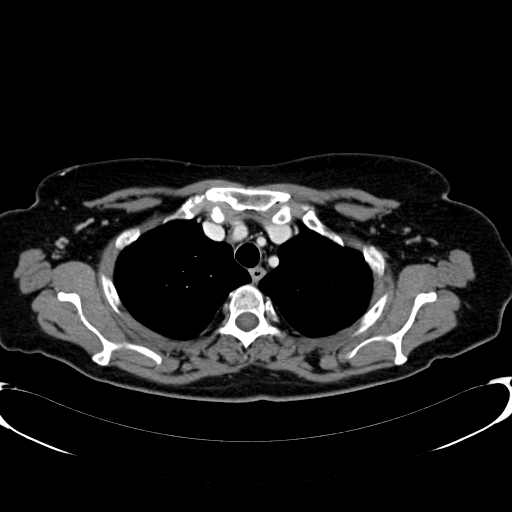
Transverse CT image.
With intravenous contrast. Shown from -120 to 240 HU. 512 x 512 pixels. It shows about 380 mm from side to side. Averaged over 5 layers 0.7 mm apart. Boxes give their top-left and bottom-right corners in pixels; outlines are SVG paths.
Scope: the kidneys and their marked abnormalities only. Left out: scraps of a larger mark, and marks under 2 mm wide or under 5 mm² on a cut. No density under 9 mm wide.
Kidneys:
The slice lies above the level of the kidney, by roughly 23 cm; no kidney tissue is cut.